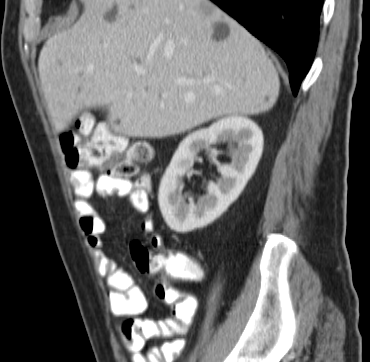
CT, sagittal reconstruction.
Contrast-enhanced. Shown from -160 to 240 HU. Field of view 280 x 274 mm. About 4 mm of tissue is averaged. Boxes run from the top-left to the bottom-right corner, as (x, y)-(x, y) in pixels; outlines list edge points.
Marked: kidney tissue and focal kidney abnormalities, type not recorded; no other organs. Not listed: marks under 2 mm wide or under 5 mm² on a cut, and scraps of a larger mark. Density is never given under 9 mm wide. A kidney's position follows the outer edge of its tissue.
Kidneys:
Right kidney tissue: (156, 114)-(266, 236).
The right kidney shows no marked lesion here.